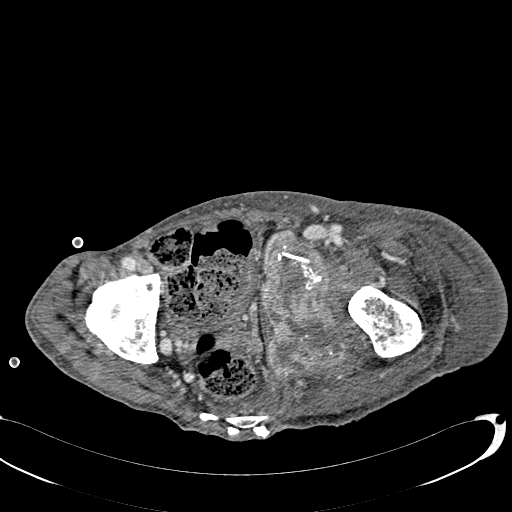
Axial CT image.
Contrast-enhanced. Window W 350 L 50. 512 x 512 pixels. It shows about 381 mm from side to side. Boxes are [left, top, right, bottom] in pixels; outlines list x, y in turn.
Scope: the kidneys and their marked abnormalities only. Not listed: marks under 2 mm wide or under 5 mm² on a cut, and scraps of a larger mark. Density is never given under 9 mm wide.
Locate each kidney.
No kidney is on this slice, which lies about 11 cm below the level of the kidney.
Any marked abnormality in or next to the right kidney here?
No.
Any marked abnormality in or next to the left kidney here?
No.